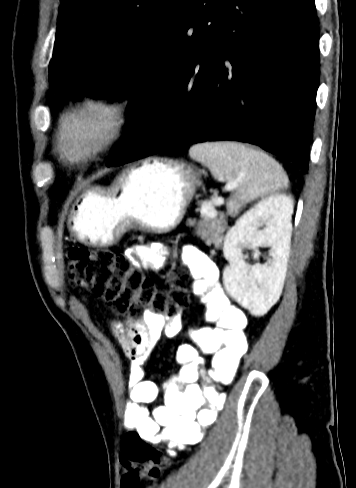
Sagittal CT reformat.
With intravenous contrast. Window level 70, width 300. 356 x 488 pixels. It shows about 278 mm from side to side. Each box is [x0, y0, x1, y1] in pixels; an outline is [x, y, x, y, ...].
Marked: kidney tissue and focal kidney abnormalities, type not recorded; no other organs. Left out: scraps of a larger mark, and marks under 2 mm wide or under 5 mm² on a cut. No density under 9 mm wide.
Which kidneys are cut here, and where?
Left kidney tissue: outline [274, 195, 288, 195, 294, 203, 292, 212, 292, 234, 290, 252, 287, 258, 287, 268, 283, 291, 277, 301, 264, 314, 256, 316, 252, 314, 248, 309, 242, 307, 227, 292, 223, 279, 225, 268, 228, 264, 228, 260, 224, 256, 223, 252, 224, 243, 225, 237, 230, 230, 246, 213, 264, 200].
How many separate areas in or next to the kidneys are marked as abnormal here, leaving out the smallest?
None.
No lesion is recorded in the left kidney on this cut.